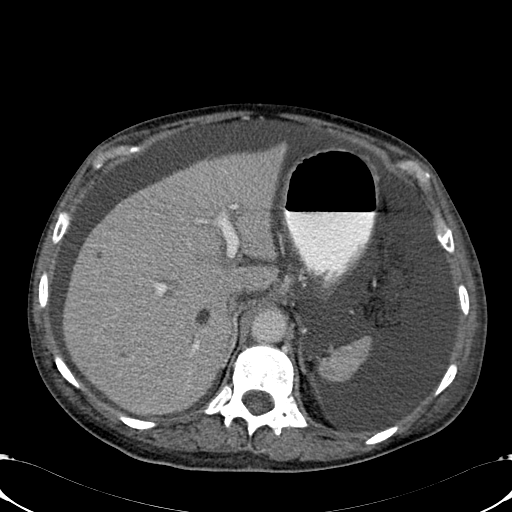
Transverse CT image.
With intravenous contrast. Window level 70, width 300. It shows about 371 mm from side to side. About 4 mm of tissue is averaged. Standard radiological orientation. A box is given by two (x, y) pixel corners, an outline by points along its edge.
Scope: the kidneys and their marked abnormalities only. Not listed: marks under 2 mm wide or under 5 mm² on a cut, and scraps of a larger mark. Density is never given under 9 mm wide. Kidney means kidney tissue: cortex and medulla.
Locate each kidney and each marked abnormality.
No kidney is on this slice, which lies roughly 3 cm above the level of the kidneys.